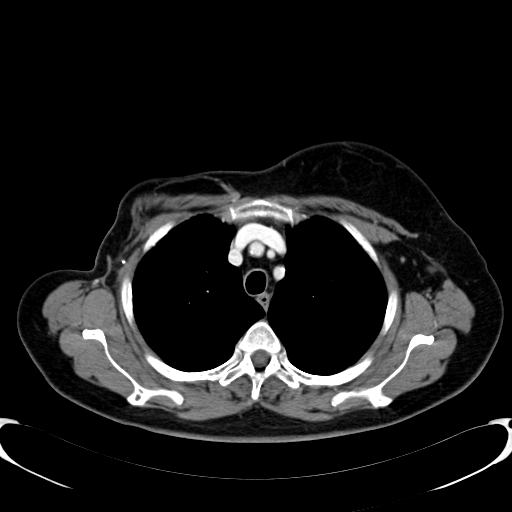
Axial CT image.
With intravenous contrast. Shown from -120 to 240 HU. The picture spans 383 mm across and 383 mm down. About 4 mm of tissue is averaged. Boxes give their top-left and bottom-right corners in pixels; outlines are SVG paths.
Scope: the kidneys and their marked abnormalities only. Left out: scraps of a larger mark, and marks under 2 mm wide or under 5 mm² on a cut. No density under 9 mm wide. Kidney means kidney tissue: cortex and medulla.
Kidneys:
The slice lies above the level of the kidneys, by about 22 cm; no kidney tissue is cut.